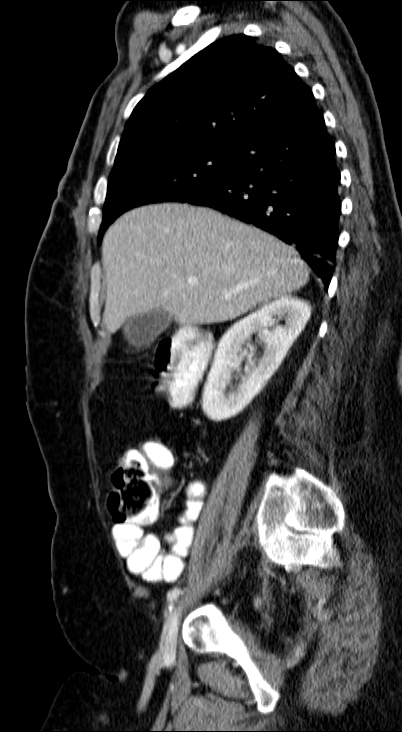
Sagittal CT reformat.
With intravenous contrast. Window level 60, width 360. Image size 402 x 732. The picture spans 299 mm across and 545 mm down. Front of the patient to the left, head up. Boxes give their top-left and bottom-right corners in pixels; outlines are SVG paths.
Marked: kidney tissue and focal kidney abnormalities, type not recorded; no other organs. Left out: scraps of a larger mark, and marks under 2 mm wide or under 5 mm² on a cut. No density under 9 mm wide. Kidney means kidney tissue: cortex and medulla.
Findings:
Right kidney x1=201 y1=294 x2=313 y2=424.
No focal abnormality is marked in the right kidney on this image.